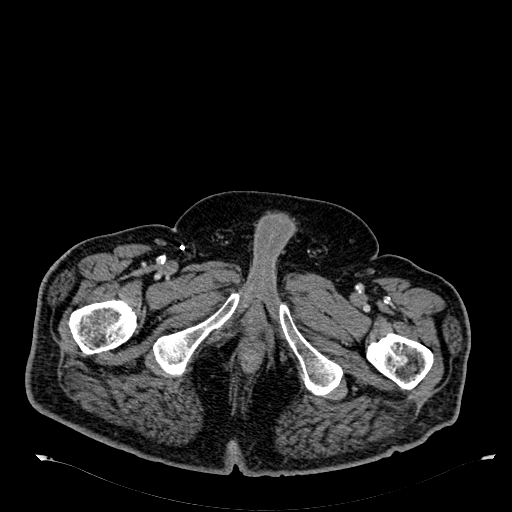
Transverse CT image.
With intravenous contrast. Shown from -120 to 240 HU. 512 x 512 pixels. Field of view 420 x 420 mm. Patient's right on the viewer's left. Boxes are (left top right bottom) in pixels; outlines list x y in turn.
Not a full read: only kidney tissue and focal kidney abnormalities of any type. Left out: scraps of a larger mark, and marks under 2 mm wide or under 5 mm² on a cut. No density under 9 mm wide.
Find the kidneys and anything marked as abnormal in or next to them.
The slice lies below the level of the kidneys, by roughly 25 cm; no kidney tissue is cut.